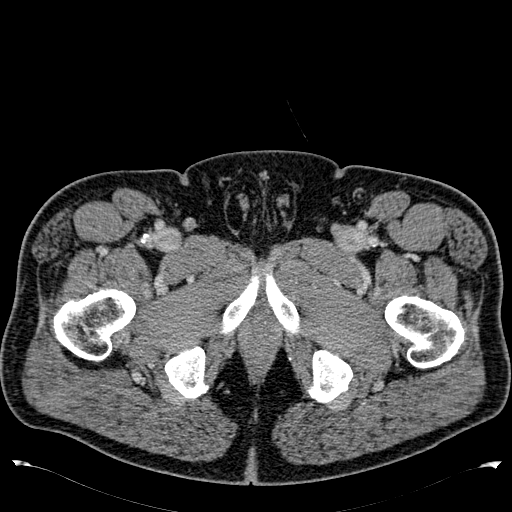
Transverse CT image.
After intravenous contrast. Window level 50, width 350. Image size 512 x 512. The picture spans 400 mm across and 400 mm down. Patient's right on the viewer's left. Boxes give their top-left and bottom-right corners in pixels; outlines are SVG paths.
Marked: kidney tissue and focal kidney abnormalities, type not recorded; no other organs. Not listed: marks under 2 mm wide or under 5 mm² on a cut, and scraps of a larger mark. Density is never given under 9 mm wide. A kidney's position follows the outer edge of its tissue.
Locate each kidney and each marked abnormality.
This slice is about 22 cm below the level of the kidneys and shows no kidney.